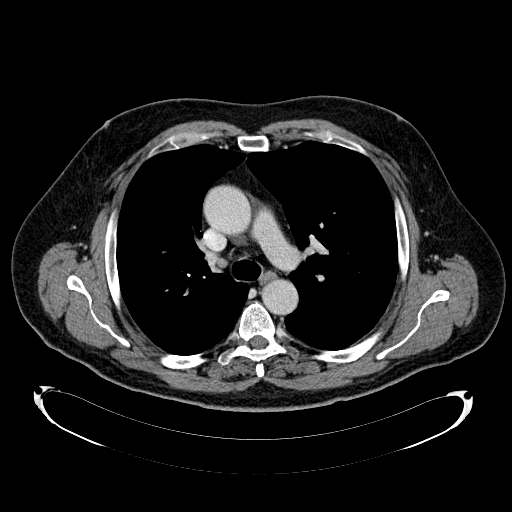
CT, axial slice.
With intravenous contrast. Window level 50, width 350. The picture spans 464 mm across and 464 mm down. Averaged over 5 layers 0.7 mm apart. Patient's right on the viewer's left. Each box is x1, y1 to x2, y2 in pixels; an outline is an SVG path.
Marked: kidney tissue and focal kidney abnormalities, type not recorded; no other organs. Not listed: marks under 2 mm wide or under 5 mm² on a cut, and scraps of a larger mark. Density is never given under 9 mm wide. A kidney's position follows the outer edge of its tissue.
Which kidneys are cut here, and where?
This slice is about 18 cm above the level of the kidneys and shows no kidney.
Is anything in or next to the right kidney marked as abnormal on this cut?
No.
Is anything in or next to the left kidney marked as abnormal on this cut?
No.